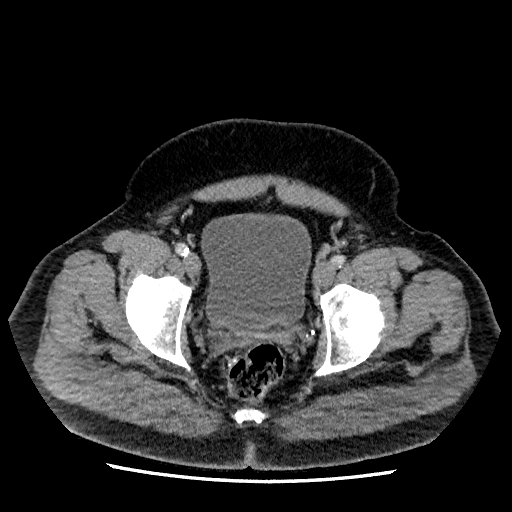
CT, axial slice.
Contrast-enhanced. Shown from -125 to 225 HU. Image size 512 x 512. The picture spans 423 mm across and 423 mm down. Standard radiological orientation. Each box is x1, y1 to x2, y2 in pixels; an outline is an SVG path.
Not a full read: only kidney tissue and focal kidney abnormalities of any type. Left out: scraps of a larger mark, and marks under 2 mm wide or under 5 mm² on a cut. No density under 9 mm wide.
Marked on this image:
The slice lies below the level of the kidneys, by about 12 cm; no kidney tissue is cut.